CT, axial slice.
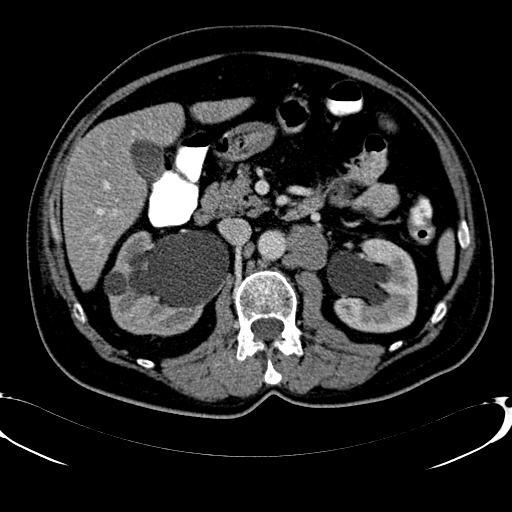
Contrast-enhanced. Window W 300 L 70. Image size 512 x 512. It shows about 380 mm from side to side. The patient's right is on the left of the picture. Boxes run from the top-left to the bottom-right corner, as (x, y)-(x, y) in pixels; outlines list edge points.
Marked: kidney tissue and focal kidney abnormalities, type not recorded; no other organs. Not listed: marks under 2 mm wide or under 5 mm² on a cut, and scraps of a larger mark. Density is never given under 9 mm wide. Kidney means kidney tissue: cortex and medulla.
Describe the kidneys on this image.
Right kidney tissue: outline (141, 231) (146, 231) (151, 236) (153, 245) (151, 249) (142, 253) (131, 263) (129, 267) (131, 270) (131, 286) (140, 295) (149, 299) (153, 303) (158, 303) (164, 307) (167, 306) (179, 308) (184, 306) (201, 306) (202, 311) (198, 319) (189, 329) (185, 331) (176, 333) (174, 335) (135, 335) (120, 327) (113, 319) (110, 308) (110, 300) (108, 299) (108, 296) (119, 296) (124, 294) (127, 291) (128, 283) (121, 273) (116, 271) (113, 272) (112, 269) (116, 266) (116, 261) (120, 250) (126, 240) (133, 234); the slice crosses its mid portion. Left kidney tissue: outline (372, 238) (381, 238) (382, 240) (391, 241) (393, 244) (397, 245) (398, 247) (406, 251) (414, 261) (416, 274) (418, 275) (418, 309) (416, 310) (415, 319) (411, 325) (405, 327) (404, 329) (393, 331) (392, 333) (375, 333) (374, 331) (362, 331) (353, 329) (352, 327) (346, 325) (343, 321) (341, 321) (334, 310) (335, 302) (342, 296) (345, 296) (346, 298) (360, 299) (369, 306) (380, 305) (388, 298) (388, 293) (381, 287) (381, 284) (387, 282) (389, 269) (384, 264) (368, 260) (368, 257) (362, 251) (362, 243) (366, 240) (371, 240), cut through its mid portion.
20 by 18 mm lesion of the right kidney, anterolateral part, at (104, 270)-(129, 297); about 5 HU inside, near water density.
No focal abnormality is marked in the left kidney on this image.